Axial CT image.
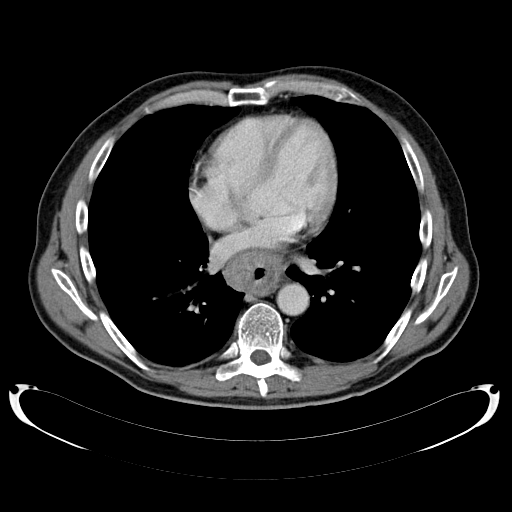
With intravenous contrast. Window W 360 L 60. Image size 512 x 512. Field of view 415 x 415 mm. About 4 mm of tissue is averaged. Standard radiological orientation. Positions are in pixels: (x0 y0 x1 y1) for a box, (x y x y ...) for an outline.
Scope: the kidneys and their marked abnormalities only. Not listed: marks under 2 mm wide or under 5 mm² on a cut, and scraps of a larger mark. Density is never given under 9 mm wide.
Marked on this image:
The slice lies above the level of the kidneys, by about 10 cm; no kidney tissue is cut.